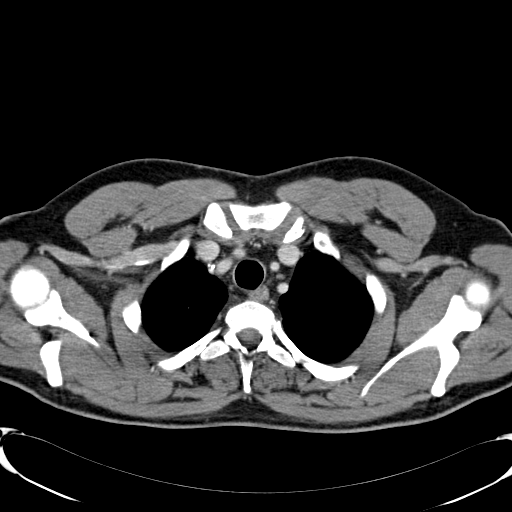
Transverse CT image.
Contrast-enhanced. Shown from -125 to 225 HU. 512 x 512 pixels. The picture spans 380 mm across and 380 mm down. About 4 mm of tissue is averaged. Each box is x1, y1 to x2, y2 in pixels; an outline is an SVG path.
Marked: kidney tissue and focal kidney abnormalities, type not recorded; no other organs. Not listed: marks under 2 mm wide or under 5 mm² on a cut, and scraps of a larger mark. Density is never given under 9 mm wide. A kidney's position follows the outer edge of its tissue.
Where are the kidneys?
The slice lies above the level of the kidneys, by roughly 22 cm; no kidney tissue is cut.
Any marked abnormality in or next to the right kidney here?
No.
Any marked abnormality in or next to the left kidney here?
No.